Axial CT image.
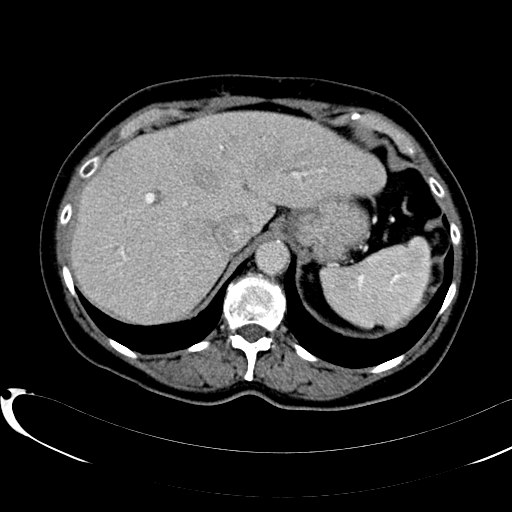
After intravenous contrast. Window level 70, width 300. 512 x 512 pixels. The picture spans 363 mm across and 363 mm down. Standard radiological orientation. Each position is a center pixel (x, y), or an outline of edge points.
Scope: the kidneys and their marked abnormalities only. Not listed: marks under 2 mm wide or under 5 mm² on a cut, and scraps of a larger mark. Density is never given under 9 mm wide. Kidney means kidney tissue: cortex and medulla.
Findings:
No kidney is on this slice, which lies less than 3 cm above the level of the kidneys.